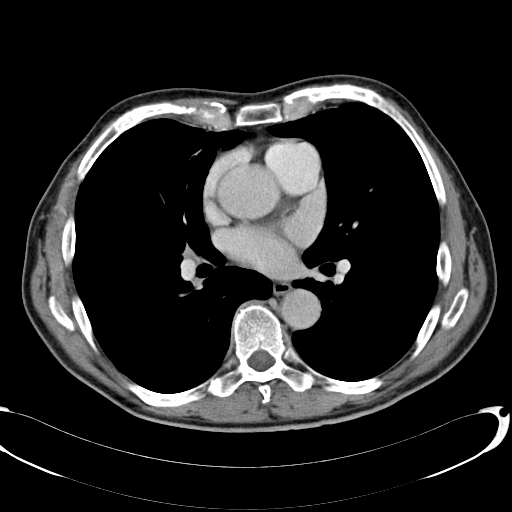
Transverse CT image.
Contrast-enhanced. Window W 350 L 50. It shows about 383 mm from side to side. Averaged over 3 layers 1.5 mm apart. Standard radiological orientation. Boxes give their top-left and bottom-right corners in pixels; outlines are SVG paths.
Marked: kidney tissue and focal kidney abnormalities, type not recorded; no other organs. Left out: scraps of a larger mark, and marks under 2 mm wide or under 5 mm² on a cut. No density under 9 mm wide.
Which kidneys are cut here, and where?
The slice lies above the level of the kidneys, by roughly 14 cm; no kidney tissue is cut.
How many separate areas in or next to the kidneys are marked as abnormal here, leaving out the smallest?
None.